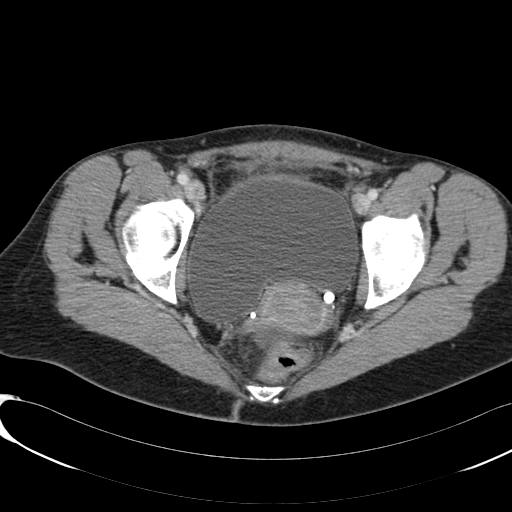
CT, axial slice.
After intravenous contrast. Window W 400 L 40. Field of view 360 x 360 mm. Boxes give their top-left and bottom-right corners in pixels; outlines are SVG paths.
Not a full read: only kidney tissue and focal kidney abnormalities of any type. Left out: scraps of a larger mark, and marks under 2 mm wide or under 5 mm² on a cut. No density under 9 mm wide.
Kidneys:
This slice is roughly 15 cm below the level of the kidneys and shows no kidney.